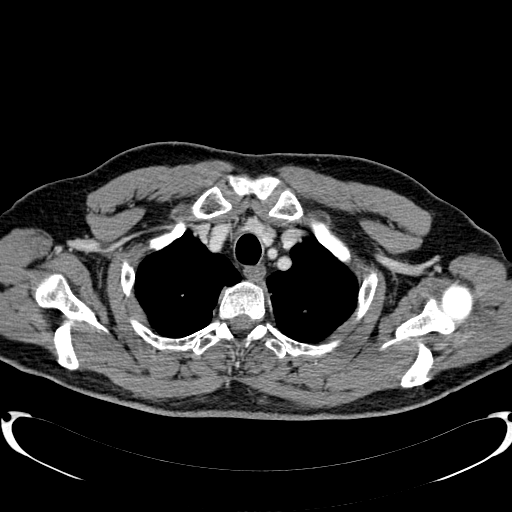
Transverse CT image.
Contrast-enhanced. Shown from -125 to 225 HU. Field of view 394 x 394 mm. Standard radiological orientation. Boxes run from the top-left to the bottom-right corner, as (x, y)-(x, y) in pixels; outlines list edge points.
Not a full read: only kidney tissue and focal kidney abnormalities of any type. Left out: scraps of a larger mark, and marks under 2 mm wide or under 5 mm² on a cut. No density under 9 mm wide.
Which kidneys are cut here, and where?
The slice lies above the level of the kidneys, by roughly 24 cm; no kidney tissue is cut.
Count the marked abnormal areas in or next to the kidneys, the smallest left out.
None.